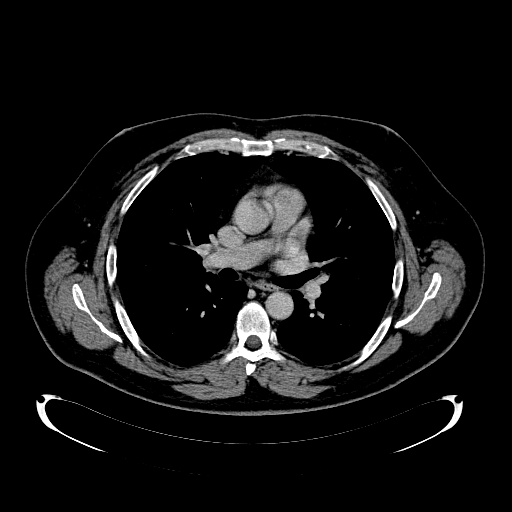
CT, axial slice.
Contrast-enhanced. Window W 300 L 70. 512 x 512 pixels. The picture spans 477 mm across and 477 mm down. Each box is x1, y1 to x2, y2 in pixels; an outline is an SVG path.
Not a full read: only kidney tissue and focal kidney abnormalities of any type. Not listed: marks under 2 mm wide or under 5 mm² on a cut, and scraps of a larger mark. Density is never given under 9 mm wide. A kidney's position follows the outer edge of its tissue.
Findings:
The slice lies above the level of the kidneys, by roughly 15 cm; no kidney tissue is cut.